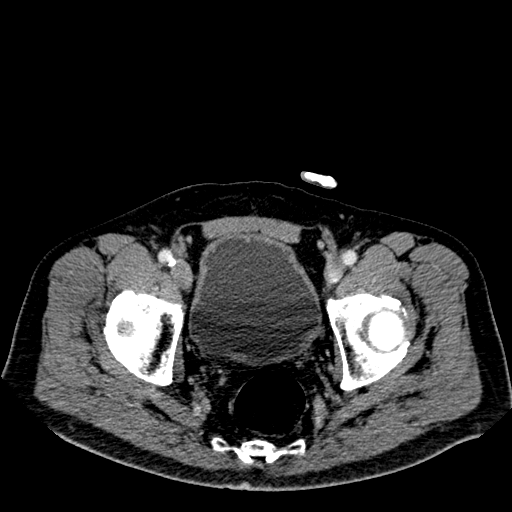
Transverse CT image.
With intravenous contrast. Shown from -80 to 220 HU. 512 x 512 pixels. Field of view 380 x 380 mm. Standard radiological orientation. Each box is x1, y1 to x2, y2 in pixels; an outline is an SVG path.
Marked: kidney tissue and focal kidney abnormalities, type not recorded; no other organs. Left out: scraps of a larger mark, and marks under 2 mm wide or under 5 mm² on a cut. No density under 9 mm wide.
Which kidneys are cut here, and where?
No kidney is on this slice, which lies about 14 cm below the level of the kidney.
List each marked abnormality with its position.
None.